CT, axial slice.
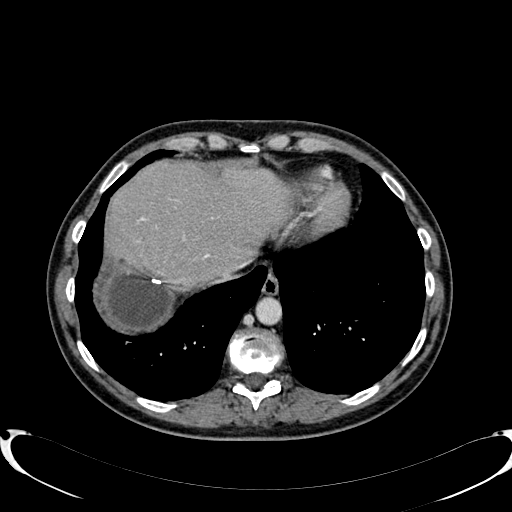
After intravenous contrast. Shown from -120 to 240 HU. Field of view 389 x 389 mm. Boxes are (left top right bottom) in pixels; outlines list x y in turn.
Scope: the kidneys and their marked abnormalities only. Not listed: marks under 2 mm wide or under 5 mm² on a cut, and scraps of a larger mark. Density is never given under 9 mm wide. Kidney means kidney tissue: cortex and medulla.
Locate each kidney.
No kidney is on this slice, which lies about 5 cm above the level of the kidneys.
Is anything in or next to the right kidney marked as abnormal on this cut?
No.
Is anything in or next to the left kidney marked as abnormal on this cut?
No.